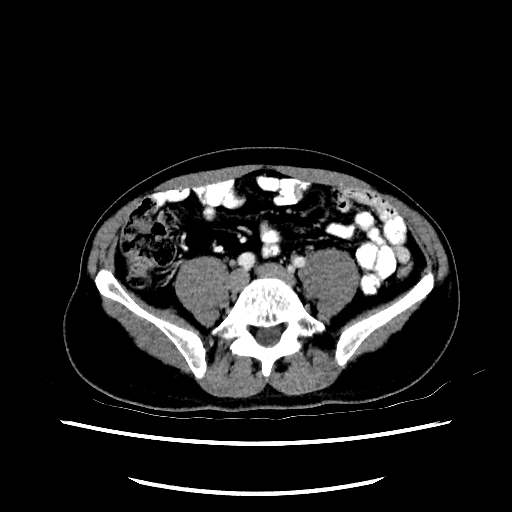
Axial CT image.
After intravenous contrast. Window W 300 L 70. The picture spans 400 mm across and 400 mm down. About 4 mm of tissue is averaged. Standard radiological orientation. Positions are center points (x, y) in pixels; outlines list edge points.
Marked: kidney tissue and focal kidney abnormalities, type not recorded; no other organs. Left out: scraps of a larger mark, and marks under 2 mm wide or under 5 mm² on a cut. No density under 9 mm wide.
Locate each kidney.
No kidney is on this slice, which lies roughly 6 cm below the level of the kidneys.
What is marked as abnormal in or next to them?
None.